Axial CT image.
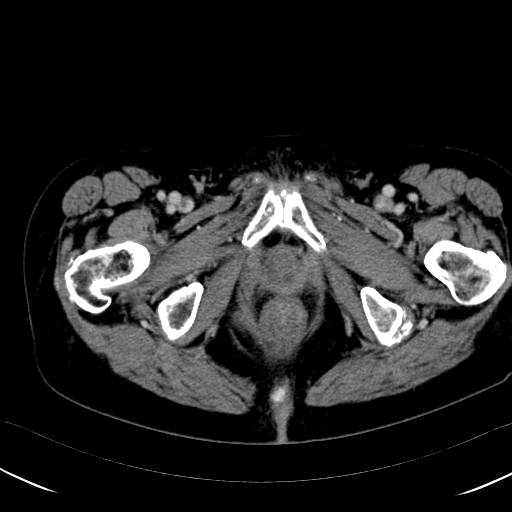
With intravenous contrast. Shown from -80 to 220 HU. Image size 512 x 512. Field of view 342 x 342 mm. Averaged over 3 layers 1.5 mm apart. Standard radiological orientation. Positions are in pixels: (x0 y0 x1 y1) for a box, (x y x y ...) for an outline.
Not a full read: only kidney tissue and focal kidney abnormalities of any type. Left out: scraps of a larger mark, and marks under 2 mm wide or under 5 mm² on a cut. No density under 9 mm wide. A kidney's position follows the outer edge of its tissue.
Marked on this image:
The slice lies below the level of the kidneys, by roughly 17 cm; no kidney tissue is cut.